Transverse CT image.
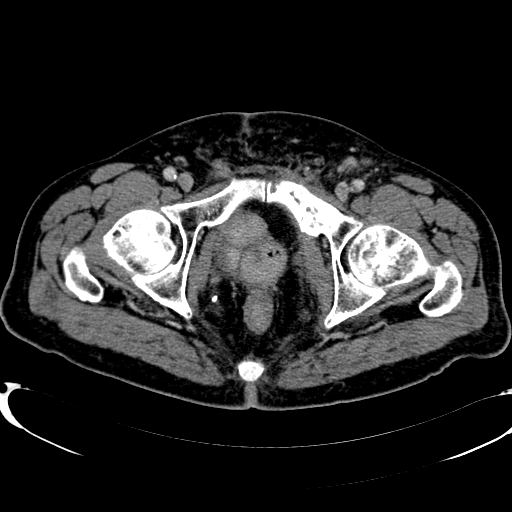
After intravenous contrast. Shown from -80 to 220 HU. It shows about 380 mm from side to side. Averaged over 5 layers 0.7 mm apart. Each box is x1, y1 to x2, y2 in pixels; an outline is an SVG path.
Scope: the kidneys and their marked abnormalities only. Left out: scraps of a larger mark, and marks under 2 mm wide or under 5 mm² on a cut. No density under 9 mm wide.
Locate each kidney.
The slice lies below the level of the kidney, by roughly 15 cm; no kidney tissue is cut.
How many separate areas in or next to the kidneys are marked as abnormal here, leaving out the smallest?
None.